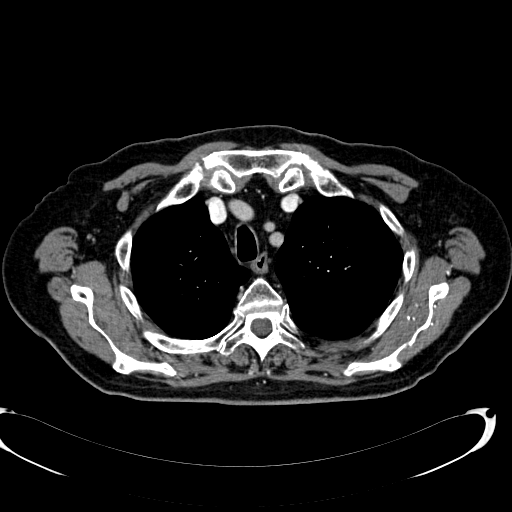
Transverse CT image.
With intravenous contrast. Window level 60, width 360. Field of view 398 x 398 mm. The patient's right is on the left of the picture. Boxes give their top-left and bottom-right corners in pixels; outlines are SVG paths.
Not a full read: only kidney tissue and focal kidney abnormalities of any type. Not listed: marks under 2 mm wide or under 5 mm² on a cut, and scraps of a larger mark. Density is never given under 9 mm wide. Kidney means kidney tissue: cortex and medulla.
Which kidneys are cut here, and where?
No kidney is on this slice, which lies about 21 cm above the level of the kidneys.
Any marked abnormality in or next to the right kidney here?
No.
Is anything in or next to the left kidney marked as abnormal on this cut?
No.